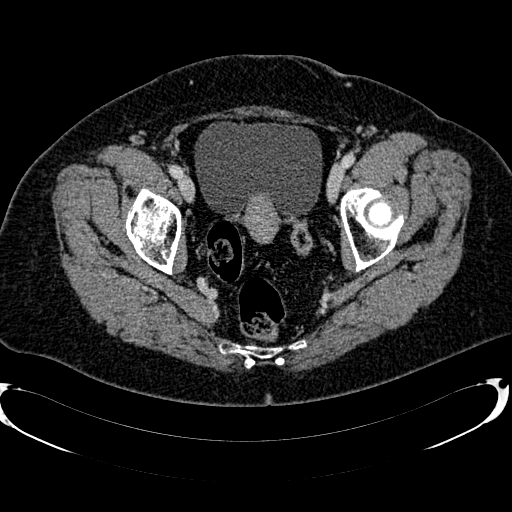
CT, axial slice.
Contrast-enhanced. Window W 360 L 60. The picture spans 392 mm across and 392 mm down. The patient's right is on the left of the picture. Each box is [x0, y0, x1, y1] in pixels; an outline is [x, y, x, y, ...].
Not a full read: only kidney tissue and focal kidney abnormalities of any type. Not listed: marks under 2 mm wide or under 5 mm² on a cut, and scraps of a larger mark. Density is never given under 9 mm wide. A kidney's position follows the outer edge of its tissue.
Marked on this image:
The slice lies below the level of the kidneys, by about 13 cm; no kidney tissue is cut.